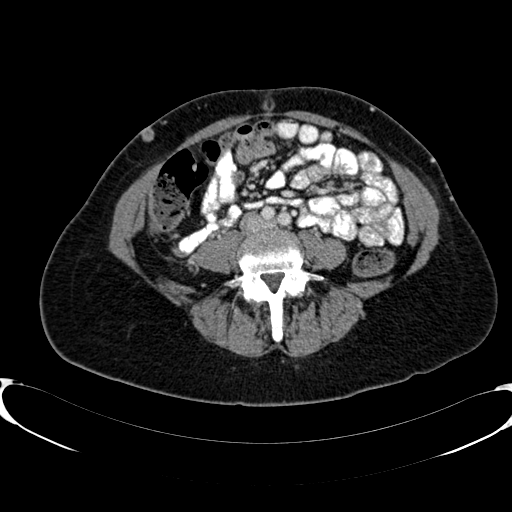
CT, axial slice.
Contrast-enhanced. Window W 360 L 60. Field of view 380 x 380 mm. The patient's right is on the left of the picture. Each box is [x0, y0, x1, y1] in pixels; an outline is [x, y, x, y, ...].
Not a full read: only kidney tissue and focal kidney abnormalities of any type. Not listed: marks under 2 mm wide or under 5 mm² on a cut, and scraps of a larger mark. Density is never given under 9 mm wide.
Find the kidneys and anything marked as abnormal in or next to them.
No kidney is on this slice, which lies roughly 3 cm below the level of the kidneys.